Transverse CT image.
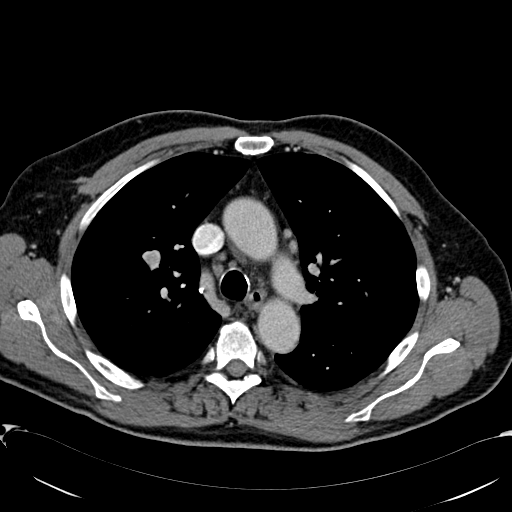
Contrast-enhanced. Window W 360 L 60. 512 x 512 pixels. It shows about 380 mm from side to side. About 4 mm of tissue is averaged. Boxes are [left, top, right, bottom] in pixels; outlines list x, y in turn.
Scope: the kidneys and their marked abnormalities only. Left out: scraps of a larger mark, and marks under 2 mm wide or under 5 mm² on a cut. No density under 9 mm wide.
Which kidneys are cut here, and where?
This slice is about 20 cm above the level of the kidney and shows no kidney.
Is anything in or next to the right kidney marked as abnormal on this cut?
No.
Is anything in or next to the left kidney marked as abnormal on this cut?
No.